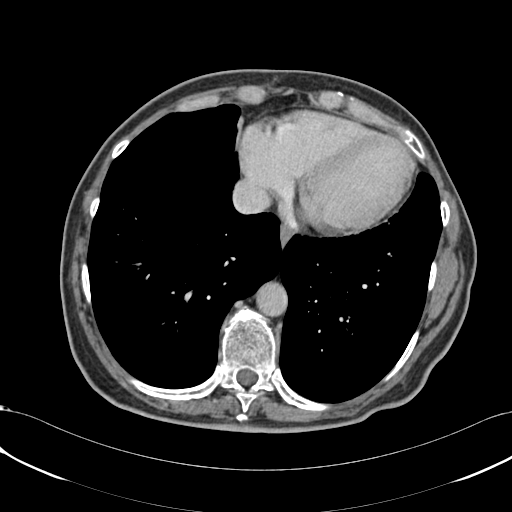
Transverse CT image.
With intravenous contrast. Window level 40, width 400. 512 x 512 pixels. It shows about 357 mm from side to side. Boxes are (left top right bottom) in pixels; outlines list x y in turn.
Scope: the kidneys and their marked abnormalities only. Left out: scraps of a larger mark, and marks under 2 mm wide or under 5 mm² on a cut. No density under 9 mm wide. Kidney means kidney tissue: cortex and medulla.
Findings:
The slice lies above the level of the kidneys, by roughly 9 cm; no kidney tissue is cut.